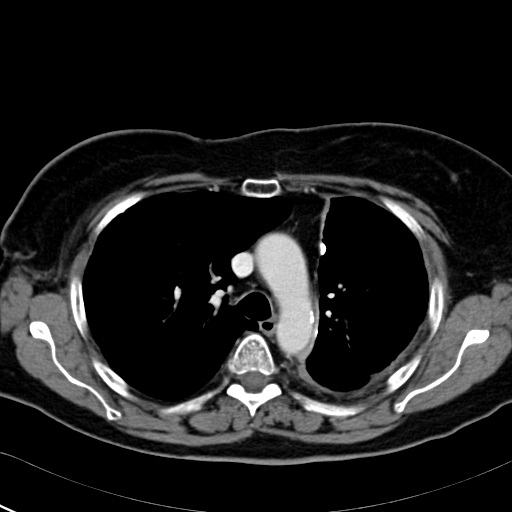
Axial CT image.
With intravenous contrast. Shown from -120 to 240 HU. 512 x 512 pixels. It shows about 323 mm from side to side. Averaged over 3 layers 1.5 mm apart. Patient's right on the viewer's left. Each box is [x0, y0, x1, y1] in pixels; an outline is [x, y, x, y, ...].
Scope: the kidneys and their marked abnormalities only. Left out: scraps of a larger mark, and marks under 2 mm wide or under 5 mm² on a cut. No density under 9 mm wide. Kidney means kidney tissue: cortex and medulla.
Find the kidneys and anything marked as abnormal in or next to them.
This slice is about 18 cm above the level of the kidneys and shows no kidney.